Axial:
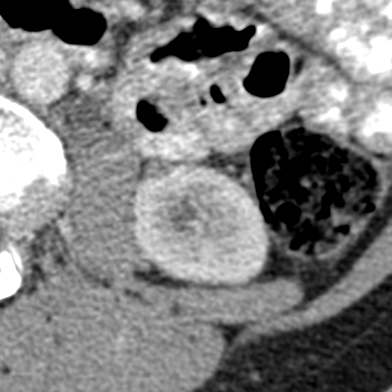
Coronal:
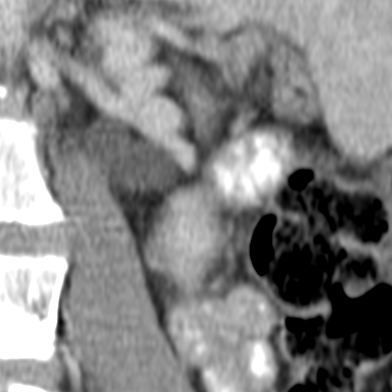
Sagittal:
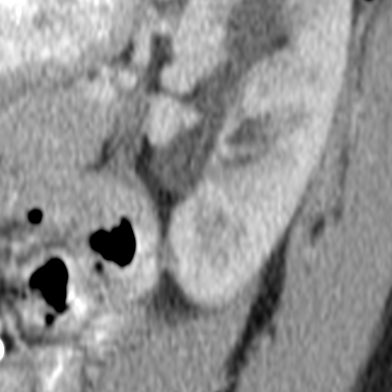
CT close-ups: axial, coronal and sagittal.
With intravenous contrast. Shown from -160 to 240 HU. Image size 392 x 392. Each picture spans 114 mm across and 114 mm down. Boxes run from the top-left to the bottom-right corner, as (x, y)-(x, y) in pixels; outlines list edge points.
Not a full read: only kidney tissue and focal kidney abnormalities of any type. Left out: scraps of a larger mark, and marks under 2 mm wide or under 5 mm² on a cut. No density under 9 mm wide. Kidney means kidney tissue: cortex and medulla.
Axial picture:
Left kidney (130, 163)-(271, 287); the slice crosses its lower third.
Focal lesion of the left kidney, anteromedial part, 7 by 4 mm, at (144, 160)-(172, 179).
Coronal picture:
Left kidney tissue: in two parts, outline (102, 16) (129, 16) (133, 20) (138, 21) (153, 43) (152, 61) (147, 65) (130, 68) (121, 73) (109, 72) (95, 56) (93, 49) (94, 22) and outline (191, 189) (198, 191) (210, 205) (222, 233) (220, 251) (208, 267) (174, 267) (168, 249) (159, 245) (156, 239) (157, 228) (174, 196) (180, 191).
8 by 7 mm focal lesion of the left kidney, lower third, outline (150, 247) (165, 247) (167, 248) (169, 250) (170, 266) (164, 269) (151, 268) (145, 257) (146, 249).
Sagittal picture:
Left kidney tissue: (165, 0)-(354, 308) (partly outside the picture).
The left kidney has a focal lesion of 7 by 5 mm, anterior lower third, at (159, 245)-(179, 270).
The focal lesion at (144, 160)-(172, 179) (axial), (143, 245)-(172, 271) (coronal) and (159, 245)-(179, 270) (sagittal) is one and the same: left kidney, anteromedial lower third, transverse 7 mm, AP 5 mm, craniocaudal 6 mm.